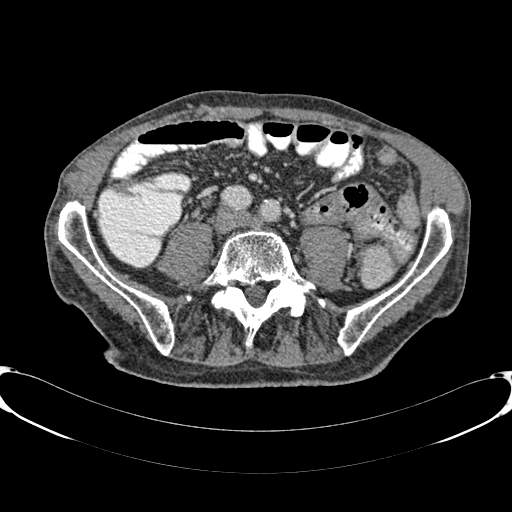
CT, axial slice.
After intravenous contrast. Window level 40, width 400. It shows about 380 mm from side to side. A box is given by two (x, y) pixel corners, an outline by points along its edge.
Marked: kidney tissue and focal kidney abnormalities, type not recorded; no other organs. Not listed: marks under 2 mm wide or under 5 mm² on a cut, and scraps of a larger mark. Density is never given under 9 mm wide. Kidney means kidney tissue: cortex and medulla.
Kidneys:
The slice lies below the level of the kidneys, by about 6 cm; no kidney tissue is cut.